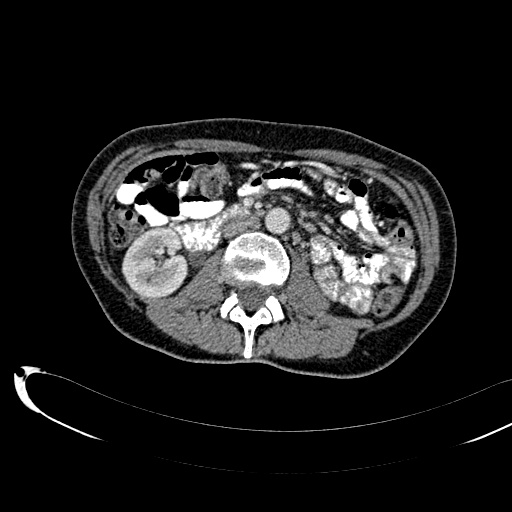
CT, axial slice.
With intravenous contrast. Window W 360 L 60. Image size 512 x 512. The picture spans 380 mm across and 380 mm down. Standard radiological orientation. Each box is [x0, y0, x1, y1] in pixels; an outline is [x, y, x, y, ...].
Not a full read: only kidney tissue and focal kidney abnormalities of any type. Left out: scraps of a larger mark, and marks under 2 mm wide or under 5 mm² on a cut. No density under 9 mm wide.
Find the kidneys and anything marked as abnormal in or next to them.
Right kidney tissue: outline [157, 228, 168, 228, 179, 236, 181, 242, 181, 250, 177, 253, 177, 254, 181, 255, 186, 261, 186, 278, 181, 286, 178, 288, 178, 290, 172, 292, 170, 295, 163, 296, 162, 298, 148, 299, 143, 298, 142, 296, 137, 294, 129, 286, 123, 274, 123, 261, 128, 249, 131, 247, 131, 245, 135, 242, 137, 238, 142, 236, 144, 233]. No left kidney on this image.
The right kidney shows no marked lesion here.